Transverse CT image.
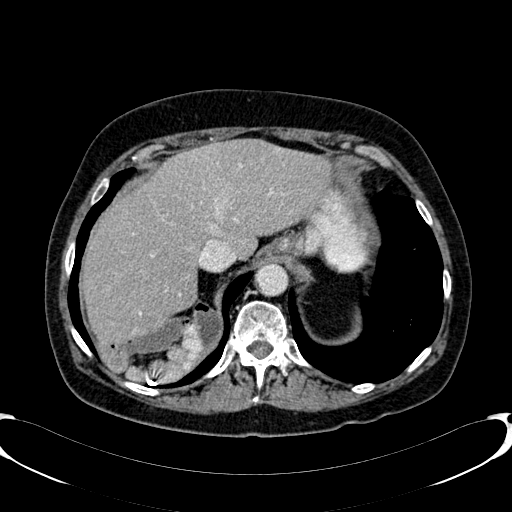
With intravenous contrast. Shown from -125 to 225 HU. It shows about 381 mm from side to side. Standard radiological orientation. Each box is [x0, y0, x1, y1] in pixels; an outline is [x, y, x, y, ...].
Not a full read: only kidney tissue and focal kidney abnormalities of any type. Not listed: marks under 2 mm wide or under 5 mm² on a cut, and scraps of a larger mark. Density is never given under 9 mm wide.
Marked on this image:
The slice lies above the level of the kidney, by less than 3 cm; no kidney tissue is cut.